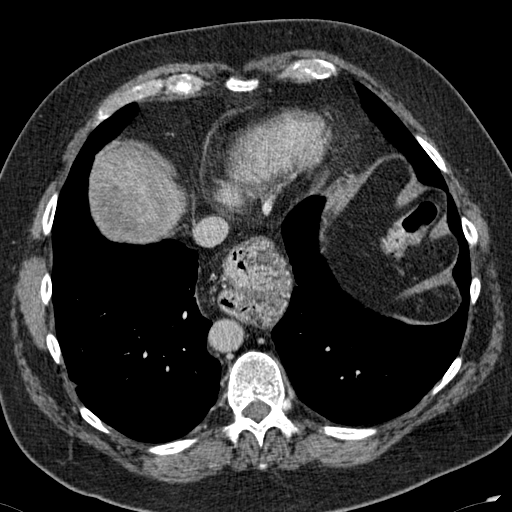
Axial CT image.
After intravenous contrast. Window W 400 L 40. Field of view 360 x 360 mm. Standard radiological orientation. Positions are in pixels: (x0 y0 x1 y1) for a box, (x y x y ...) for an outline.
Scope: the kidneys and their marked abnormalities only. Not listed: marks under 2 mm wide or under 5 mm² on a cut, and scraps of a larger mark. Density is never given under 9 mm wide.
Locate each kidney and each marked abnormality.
This slice is roughly 6 cm above the level of the kidneys and shows no kidney.